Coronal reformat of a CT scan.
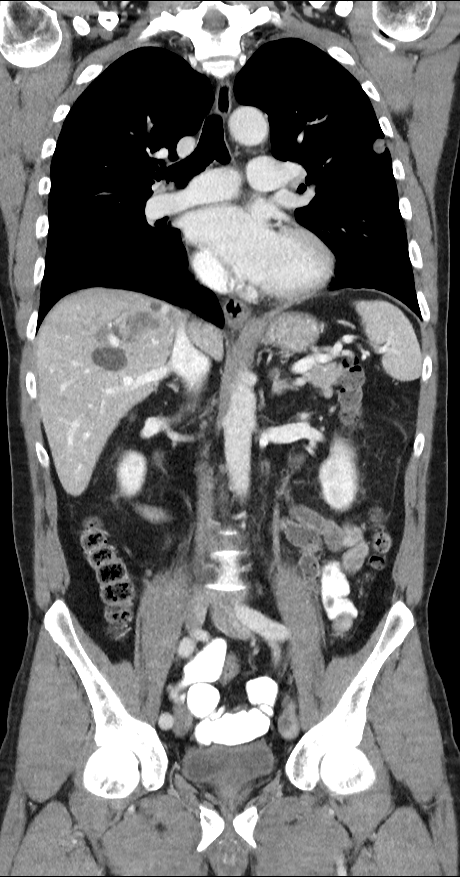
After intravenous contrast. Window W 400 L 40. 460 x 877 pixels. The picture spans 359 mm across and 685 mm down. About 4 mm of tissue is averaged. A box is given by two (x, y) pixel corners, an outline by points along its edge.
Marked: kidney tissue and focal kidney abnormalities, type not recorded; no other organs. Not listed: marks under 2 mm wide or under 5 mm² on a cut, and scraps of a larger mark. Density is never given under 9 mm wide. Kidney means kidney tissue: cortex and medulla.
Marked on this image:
The right renal parenchyma is at (116, 450)-(147, 498). Left kidney (317, 437)-(359, 513).
- Right renal focal lesion, at (128, 414)-(135, 421); only its edge is cut here.
The left kidney shows no marked focal lesion here.